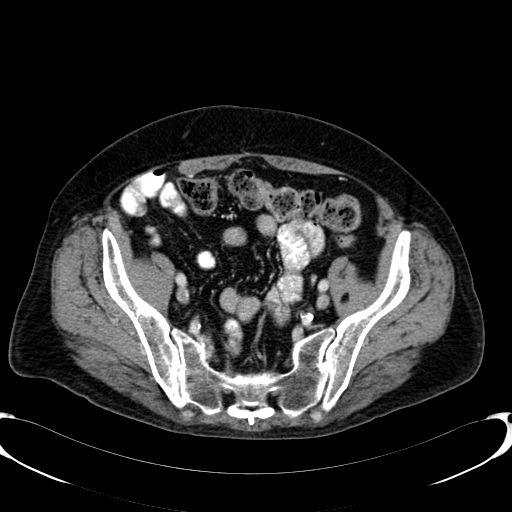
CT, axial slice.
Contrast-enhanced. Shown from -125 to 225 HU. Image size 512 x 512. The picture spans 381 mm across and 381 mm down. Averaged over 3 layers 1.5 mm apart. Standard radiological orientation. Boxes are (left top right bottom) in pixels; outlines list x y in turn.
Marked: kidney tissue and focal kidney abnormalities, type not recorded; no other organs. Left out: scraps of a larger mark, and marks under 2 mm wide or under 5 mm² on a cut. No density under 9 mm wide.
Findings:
No kidney is on this slice, which lies about 6 cm below the level of the kidney.